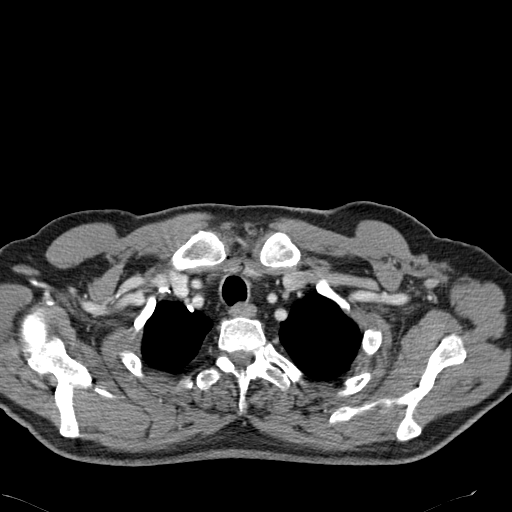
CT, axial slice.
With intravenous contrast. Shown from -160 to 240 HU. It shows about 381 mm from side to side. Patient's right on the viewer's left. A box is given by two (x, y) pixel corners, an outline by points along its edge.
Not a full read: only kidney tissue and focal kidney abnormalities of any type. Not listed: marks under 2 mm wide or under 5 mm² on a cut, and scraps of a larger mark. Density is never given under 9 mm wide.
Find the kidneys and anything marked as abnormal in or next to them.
No kidney is on this slice, which lies roughly 24 cm above the level of the kidneys.